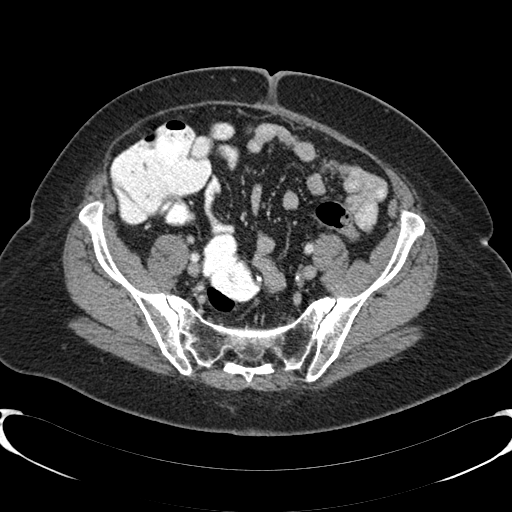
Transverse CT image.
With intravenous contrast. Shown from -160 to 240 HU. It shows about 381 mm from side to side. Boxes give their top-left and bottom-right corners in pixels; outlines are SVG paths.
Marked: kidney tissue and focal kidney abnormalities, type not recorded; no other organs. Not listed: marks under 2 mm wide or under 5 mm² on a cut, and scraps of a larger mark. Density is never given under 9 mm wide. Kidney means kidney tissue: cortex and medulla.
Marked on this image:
No kidney is on this slice, which lies roughly 8 cm below the level of the kidneys.